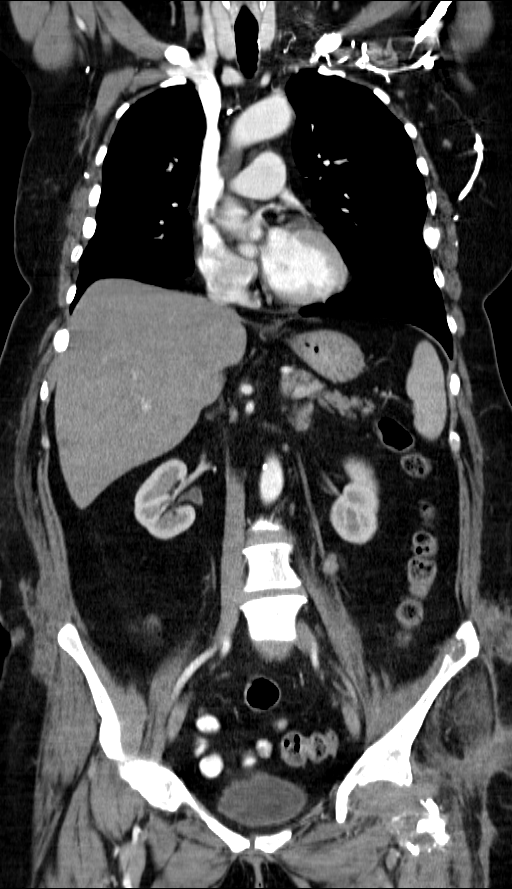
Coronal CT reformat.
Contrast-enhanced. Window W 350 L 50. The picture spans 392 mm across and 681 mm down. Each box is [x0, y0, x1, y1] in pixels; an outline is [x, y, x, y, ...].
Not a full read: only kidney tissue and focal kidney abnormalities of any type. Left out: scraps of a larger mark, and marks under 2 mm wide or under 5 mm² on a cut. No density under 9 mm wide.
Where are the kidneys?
Right kidney tissue: outline [171, 459, 181, 460, 186, 465, 187, 476, 185, 479, 179, 481, 172, 489, 164, 512, 170, 515, 174, 513, 175, 510, 191, 505, 195, 510, 195, 521, 188, 529, 179, 535, 171, 539, 165, 540, 158, 539, 152, 535, 137, 520, 135, 496, 139, 488, 148, 477, 161, 464]. Left kidney tissue: outline [348, 462, 359, 462, 369, 466, 373, 480, 378, 486, 377, 500, 379, 505, 376, 507, 379, 511, 377, 513, 377, 529, 376, 532, 370, 538, 369, 542, 364, 544, 352, 544, 345, 541, 334, 529, 331, 521, 331, 514, 334, 504, 340, 498, 344, 491, 344, 487, 350, 481, 348, 473, 344, 468].
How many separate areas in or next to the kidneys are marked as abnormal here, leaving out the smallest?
None.
No focal lesion is recorded in either kidney on this cut.